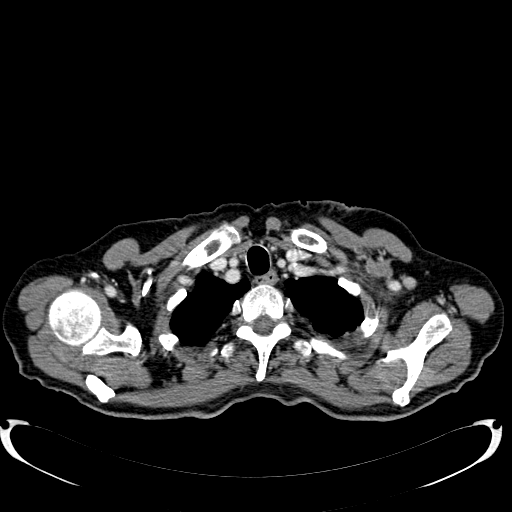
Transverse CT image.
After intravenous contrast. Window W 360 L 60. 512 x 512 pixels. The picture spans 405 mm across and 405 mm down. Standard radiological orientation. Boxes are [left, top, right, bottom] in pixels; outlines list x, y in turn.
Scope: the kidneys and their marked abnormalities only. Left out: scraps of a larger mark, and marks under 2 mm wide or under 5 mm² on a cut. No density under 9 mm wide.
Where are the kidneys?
No kidney is on this slice, which lies about 27 cm above the level of the kidney.
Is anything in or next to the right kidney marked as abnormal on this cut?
No.
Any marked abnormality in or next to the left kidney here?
No.